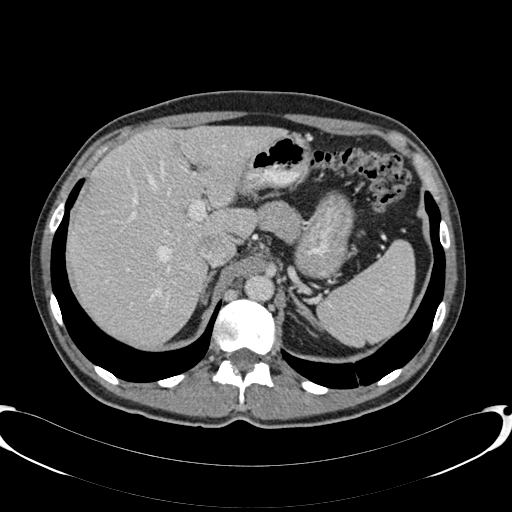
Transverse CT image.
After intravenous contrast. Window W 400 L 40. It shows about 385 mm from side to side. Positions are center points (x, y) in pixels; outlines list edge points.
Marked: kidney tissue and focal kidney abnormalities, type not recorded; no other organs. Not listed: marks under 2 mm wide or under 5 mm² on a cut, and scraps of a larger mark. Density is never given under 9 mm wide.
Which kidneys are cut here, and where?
This slice is less than 3 cm above the level of the kidneys and shows no kidney.
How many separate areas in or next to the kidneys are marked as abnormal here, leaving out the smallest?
None.